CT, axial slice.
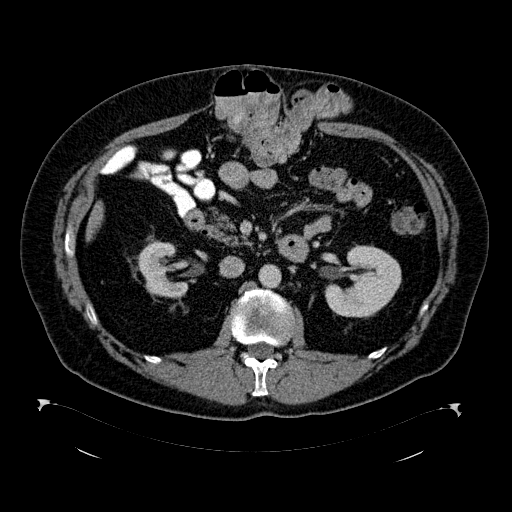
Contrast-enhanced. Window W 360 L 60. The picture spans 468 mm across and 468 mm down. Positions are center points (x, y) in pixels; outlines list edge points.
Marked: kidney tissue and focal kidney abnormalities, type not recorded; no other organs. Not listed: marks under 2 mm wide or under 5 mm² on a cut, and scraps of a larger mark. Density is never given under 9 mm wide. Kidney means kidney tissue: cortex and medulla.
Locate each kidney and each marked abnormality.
Right kidney tissue: outline (153, 243) (170, 243) (175, 246) (176, 252) (171, 256) (163, 257) (160, 261) (165, 268) (166, 276) (170, 280) (174, 282) (186, 282) (188, 284) (188, 291) (184, 295) (178, 298) (166, 298) (155, 295) (148, 290) (145, 278) (139, 269) (139, 256) (140, 253), at the level of its middle third. Left kidney tissue: outline (356, 246) (373, 246) (387, 252) (395, 258) (401, 270) (401, 283) (393, 299) (384, 308) (368, 317) (344, 316) (334, 311) (326, 301) (325, 297) (325, 287) (327, 285) (337, 284) (343, 289) (346, 289) (354, 283) (354, 279) (356, 277) (359, 277) (369, 272) (366, 267) (353, 267) (348, 263) (347, 252) (351, 248), at the level of its middle third.
No focal abnormality is marked in either kidney on this image.